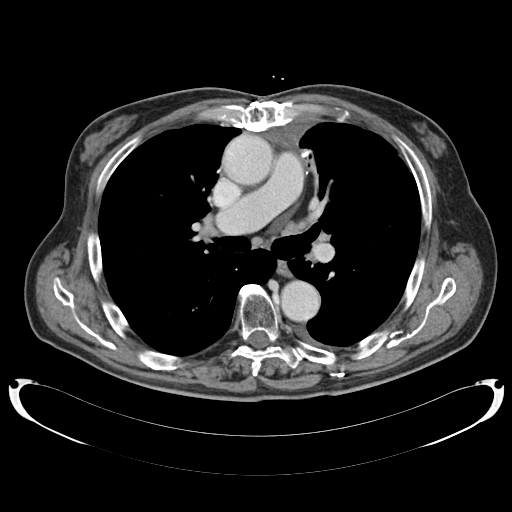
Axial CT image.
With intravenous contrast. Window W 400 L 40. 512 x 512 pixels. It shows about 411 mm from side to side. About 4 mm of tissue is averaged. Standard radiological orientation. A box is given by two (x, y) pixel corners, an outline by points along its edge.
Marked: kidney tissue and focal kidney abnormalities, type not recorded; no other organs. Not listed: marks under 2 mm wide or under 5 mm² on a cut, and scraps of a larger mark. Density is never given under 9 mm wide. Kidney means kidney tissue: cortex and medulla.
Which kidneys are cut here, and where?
No kidney is on this slice, which lies about 15 cm above the level of the kidneys.
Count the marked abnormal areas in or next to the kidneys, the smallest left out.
None.